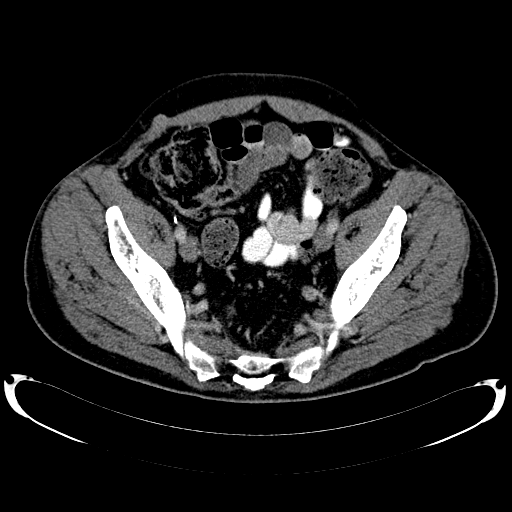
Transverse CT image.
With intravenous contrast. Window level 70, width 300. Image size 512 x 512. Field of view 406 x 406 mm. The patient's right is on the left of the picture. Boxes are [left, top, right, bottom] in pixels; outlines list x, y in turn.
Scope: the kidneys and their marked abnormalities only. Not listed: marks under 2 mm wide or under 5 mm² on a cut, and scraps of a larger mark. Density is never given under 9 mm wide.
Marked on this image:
This slice is about 12 cm below the level of the kidneys and shows no kidney.